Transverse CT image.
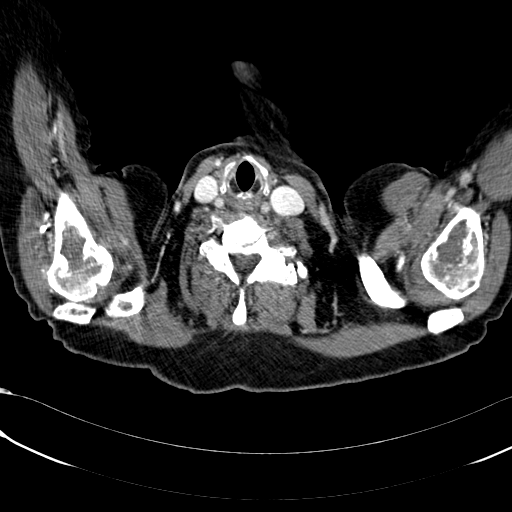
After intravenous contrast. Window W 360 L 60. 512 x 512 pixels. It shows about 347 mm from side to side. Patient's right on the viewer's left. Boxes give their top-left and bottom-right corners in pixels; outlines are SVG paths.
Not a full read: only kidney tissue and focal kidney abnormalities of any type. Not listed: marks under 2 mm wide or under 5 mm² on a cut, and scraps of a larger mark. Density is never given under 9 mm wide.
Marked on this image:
The slice lies above the level of the kidneys, by about 24 cm; no kidney tissue is cut.